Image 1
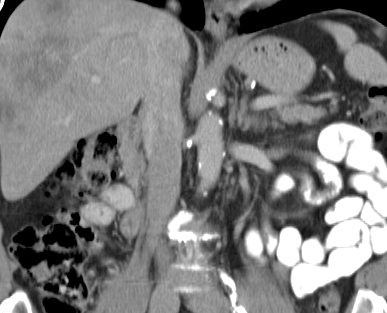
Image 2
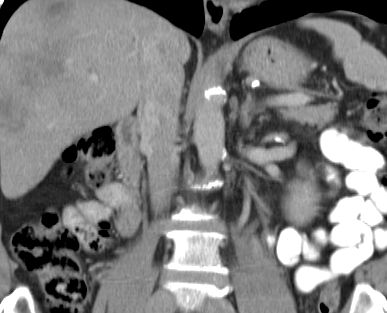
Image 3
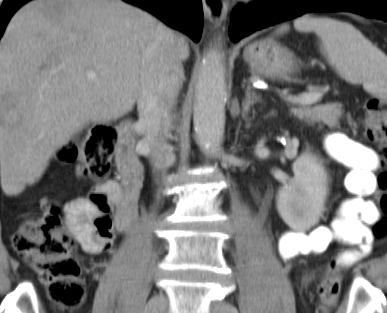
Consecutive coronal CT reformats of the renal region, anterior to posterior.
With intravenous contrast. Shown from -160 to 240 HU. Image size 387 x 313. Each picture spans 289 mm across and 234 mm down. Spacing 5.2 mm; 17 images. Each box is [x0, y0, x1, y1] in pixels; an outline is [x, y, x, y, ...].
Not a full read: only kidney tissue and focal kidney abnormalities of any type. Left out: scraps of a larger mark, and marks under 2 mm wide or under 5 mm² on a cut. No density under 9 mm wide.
The left kidney comes into view on image 2. Image 2: left kidney [284, 178, 317, 227]. Images 1 to 3: no focal lesion recorded.
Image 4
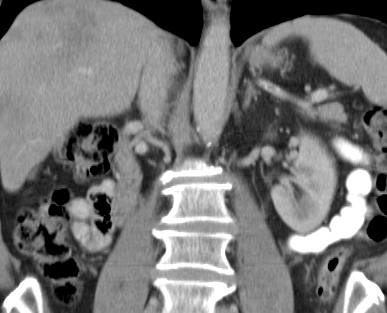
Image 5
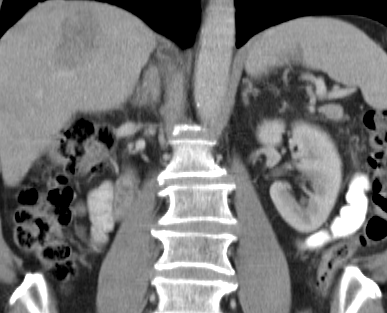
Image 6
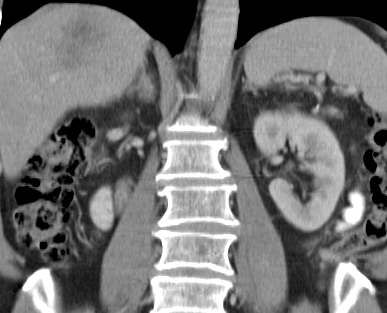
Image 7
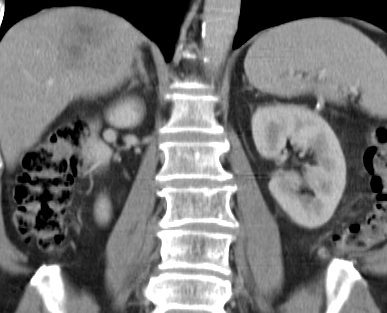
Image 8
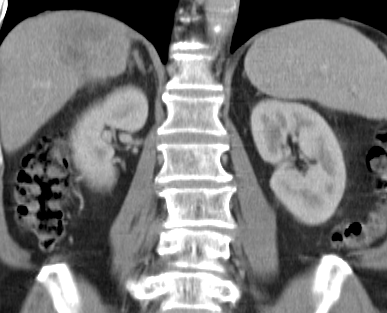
Right kidney: first seen on image 7. Image 4: left kidney [270, 131, 338, 237]. No focal lesion is marked on images 4 to 8.
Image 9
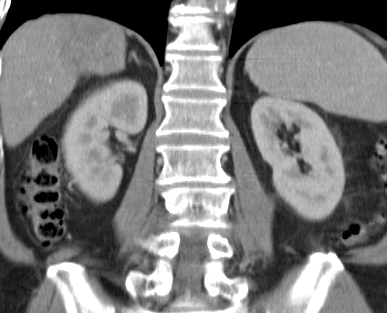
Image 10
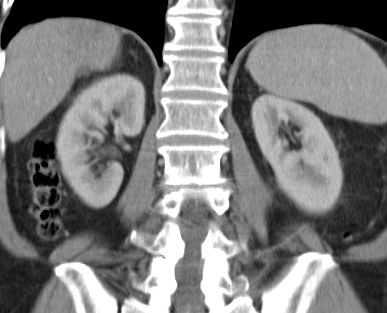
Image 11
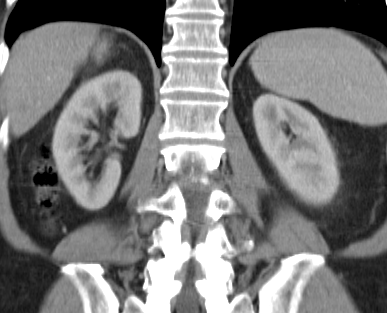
Image 11: right kidney [50, 67, 144, 213] and left kidney [251, 91, 341, 205]. Images 9 to 11: no focal lesion recorded.
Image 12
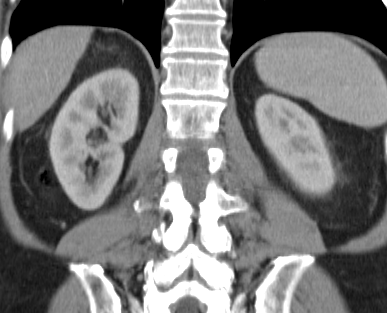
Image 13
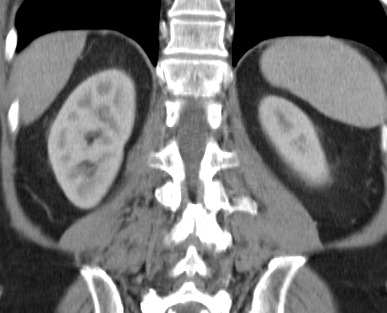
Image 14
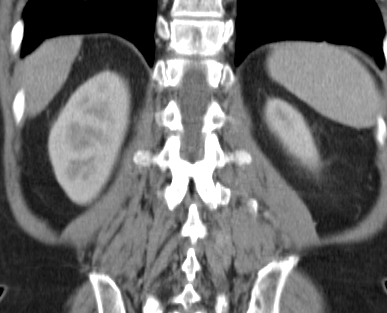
On image 13, right kidney [46, 66, 138, 211] and left kidney [258, 93, 330, 182]. Images 12 to 14: no focal lesion recorded.
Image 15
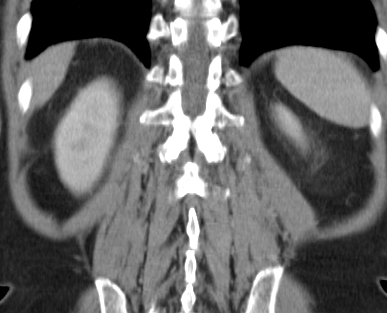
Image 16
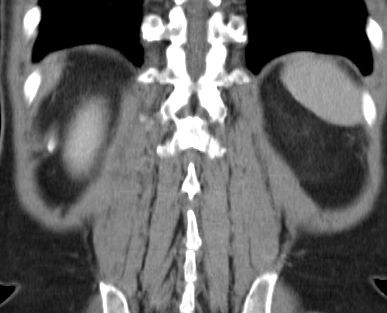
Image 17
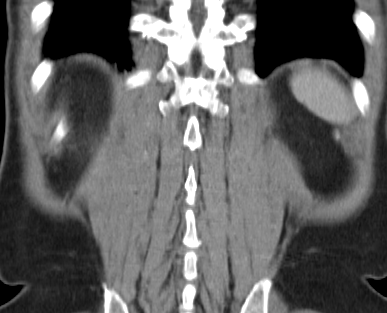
Image 16: right kidney [63, 106, 108, 177]. Images 15 to 17: no focal lesion recorded. The left kidney ends on image 15. The right kidney ends on image 16.
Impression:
Right kidney: about 11 cm long, about 160 mL of kidney tissue, no marked focal lesions.
The left kidney measures about 11.5 cm from pole to pole (tissue volume about 180 mL), with no marked focal lesions.